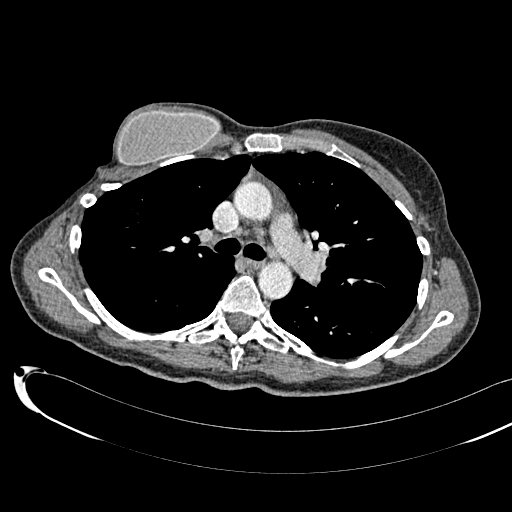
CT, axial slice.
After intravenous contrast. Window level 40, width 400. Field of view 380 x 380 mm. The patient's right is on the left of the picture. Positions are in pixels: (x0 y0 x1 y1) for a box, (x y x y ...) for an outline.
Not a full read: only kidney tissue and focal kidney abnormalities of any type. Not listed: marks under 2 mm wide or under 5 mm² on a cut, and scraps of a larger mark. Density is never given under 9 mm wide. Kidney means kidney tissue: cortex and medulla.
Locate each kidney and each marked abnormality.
No kidney is on this slice, which lies about 15 cm above the level of the kidneys.